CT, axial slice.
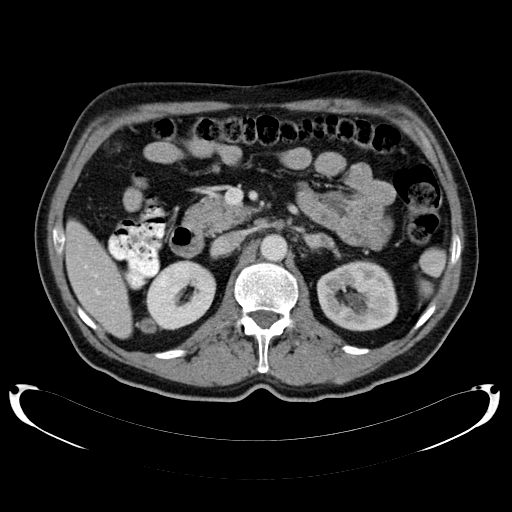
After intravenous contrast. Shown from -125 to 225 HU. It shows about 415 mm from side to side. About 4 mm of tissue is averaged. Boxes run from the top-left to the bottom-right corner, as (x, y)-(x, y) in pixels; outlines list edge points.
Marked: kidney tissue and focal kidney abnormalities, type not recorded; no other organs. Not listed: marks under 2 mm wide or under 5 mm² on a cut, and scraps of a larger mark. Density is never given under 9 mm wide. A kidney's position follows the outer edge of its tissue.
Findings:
Right kidney (145, 259)-(218, 331), cut through its mid portion. Left kidney (315, 260)-(399, 333).
No focal abnormality is recorded in either kidney on this cut.